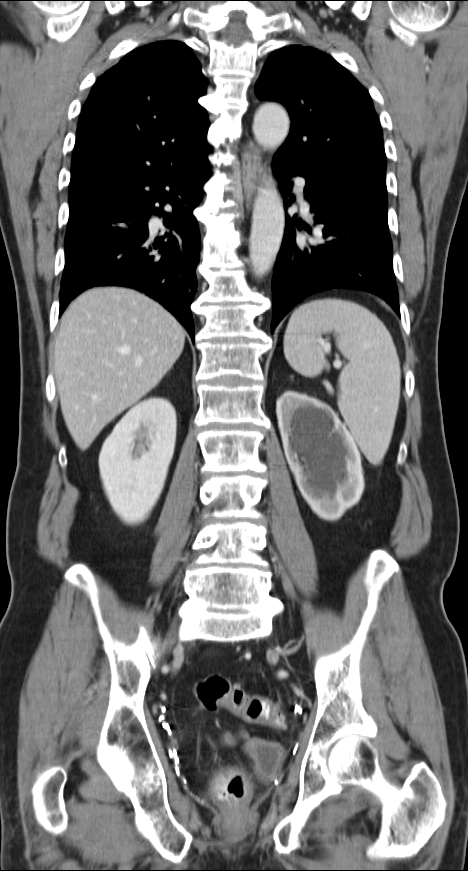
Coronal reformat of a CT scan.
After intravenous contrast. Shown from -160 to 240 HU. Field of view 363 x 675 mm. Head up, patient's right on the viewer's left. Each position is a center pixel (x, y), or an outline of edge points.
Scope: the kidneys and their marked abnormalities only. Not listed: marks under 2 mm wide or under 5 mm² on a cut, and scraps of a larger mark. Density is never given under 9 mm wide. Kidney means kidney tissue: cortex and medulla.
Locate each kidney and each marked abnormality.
Right kidney tissue: outline (148, 397) (158, 397) (164, 399) (169, 402) (174, 408) (176, 413) (175, 444) (164, 484) (155, 505) (144, 520) (139, 522) (129, 522) (124, 520) (118, 514) (109, 500) (104, 487) (104, 483) (101, 479) (98, 461) (104, 442) (118, 424) (131, 408). Left kidney tissue: outline (286, 391) (295, 391) (308, 395) (312, 398) (321, 400) (333, 409) (347, 429) (361, 455) (364, 481) (364, 489) (361, 498) (338, 520) (323, 520) (312, 510) (303, 498) (292, 473) (283, 447) (276, 414) (276, 402) (278, 398).
No focal abnormality is marked in either kidney on this image.